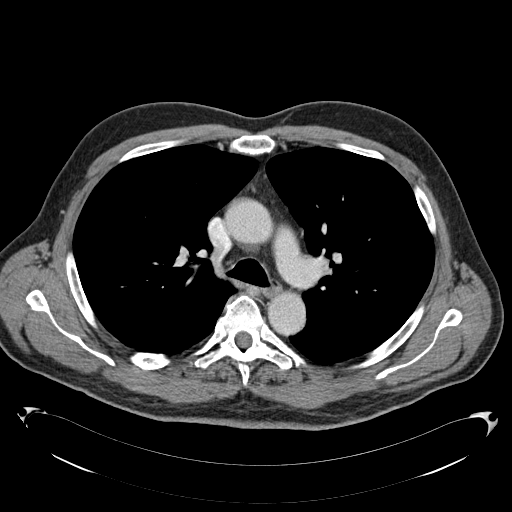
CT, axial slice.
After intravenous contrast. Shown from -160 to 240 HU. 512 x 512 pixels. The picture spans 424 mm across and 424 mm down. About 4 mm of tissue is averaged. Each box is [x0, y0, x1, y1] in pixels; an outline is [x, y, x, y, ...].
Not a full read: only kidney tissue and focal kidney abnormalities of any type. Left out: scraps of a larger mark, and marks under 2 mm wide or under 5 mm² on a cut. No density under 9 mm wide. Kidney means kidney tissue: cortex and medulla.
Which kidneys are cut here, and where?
The slice lies above the level of the kidney, by about 18 cm; no kidney tissue is cut.
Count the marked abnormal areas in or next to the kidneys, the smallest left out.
None.